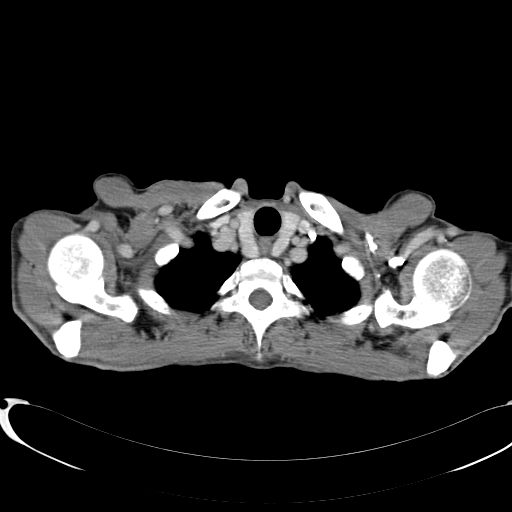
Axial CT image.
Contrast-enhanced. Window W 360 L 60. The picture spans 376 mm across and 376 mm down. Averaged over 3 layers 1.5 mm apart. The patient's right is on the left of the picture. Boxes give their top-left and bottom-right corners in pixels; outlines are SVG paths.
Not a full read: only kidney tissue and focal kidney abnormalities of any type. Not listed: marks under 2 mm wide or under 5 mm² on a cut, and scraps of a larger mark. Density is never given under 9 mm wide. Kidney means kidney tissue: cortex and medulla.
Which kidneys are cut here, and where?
No kidney is on this slice, which lies about 25 cm above the level of the kidneys.
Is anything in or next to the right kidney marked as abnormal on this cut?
No.
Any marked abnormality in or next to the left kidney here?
No.